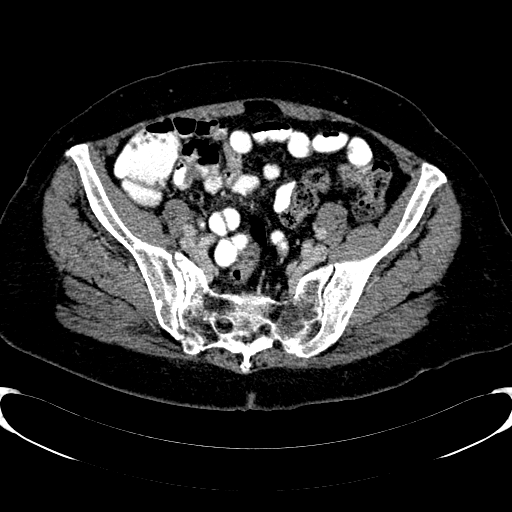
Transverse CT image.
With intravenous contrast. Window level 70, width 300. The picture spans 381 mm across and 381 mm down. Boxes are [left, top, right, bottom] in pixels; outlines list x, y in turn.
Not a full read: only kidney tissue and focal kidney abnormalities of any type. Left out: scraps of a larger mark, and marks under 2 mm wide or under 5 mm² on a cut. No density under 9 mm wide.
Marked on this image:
The slice lies below the level of the kidneys, by about 6 cm; no kidney tissue is cut.